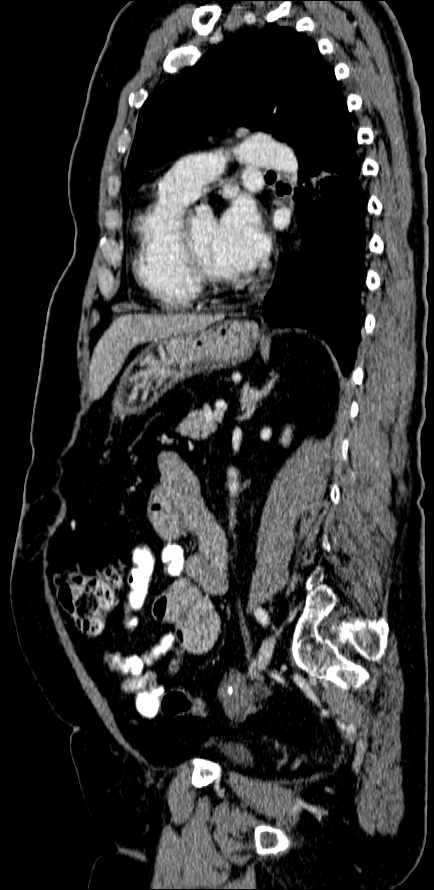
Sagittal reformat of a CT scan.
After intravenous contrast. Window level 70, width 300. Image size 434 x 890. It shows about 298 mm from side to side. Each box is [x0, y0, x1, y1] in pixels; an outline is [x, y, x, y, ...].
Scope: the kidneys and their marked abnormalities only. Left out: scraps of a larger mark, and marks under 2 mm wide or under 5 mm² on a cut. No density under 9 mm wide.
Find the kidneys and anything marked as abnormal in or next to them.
Left kidney tissue: in two parts, outline [231, 467, 234, 467, 236, 469, 239, 476, 239, 489, 237, 491, 232, 491, 228, 488, 228, 471] and [279, 426, 293, 447].